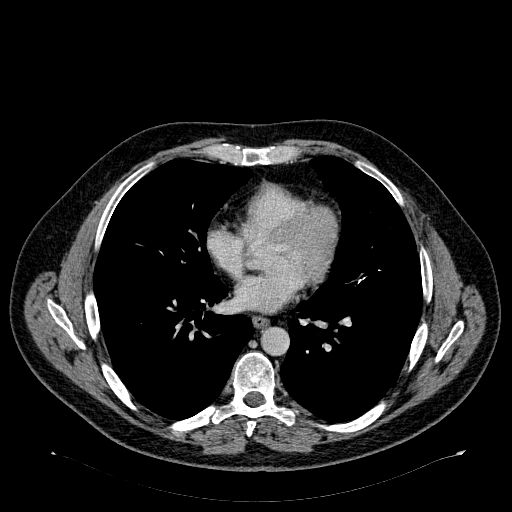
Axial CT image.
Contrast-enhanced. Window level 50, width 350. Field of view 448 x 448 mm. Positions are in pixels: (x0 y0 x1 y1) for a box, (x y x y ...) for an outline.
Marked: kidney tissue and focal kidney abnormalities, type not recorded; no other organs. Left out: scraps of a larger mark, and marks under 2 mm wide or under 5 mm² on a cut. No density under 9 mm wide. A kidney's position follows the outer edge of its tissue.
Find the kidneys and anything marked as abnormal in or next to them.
The slice lies above the level of the kidneys, by roughly 12 cm; no kidney tissue is cut.